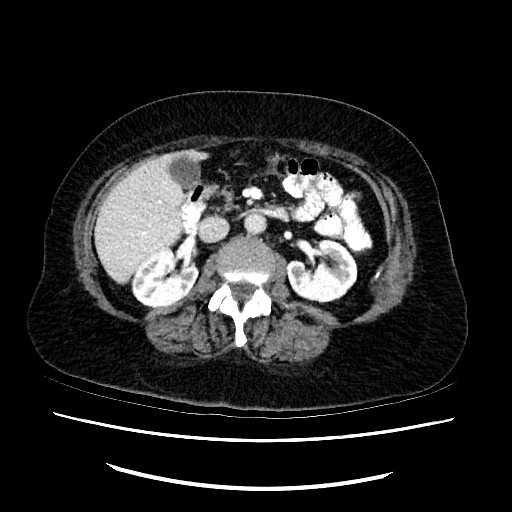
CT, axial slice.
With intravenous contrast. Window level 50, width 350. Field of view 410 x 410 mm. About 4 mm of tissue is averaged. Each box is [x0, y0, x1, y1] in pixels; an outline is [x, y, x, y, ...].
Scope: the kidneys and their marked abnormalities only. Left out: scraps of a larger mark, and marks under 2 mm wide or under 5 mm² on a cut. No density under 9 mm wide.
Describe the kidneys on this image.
Right kidney tissue: outline [165, 250, 170, 250, 173, 253, 176, 265, 173, 270, 163, 278, 164, 278, 177, 278, 183, 269, 190, 267, 195, 267, 198, 270, 198, 278, 188, 295, 180, 301, 167, 306, 160, 307, 150, 307, 143, 305, 138, 301, 134, 294, 134, 278, 144, 263]. Left kidney tissue: outline [323, 240, 334, 241, 345, 247, 357, 265, 357, 279, 355, 283, 343, 296, 329, 302, 314, 301, 300, 296, 292, 288, 287, 272, 287, 266, 291, 262, 302, 262, 305, 268, 311, 274, 314, 274, 318, 265, 322, 262, 331, 267, 333, 265, 333, 260, 329, 256, 324, 255, 320, 249, 320, 242], cut through its middle third.
No focal abnormality is recorded in either kidney on this cut.